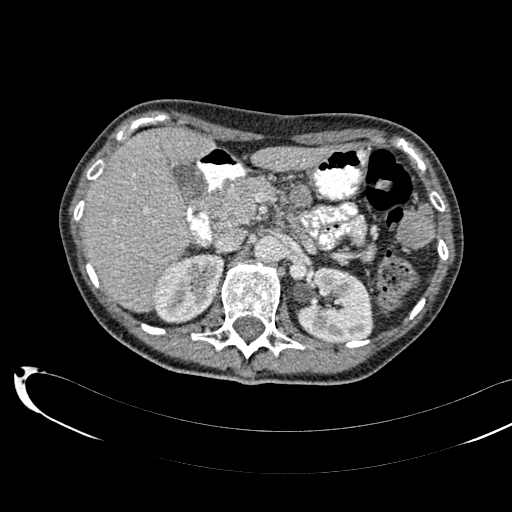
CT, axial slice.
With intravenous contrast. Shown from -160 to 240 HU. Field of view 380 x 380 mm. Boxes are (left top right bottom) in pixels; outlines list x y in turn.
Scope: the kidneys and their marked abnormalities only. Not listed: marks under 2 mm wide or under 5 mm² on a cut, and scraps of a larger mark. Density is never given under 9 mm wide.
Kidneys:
Right kidney tissue: outline (202 255 220 257 223 262 221 278 218 282 216 294 213 297 212 303 206 310 204 310 201 314 196 315 190 321 179 323 164 321 159 317 155 310 154 287 156 280 170 265 178 263 179 261 185 259 189 259 190 257), cut through its upper pole. Left kidney tissue: outline (321 268 337 269 338 271 345 272 346 274 354 276 364 284 366 291 369 295 369 299 371 300 373 319 372 333 368 337 360 338 359 340 355 341 346 342 323 341 307 333 300 325 298 313 305 307 318 306 322 310 339 310 341 308 339 305 335 305 335 297 330 294 332 291 331 290 323 290 318 289 316 287 314 275 315 272).
No focal abnormality is marked in the left kidney on this image.